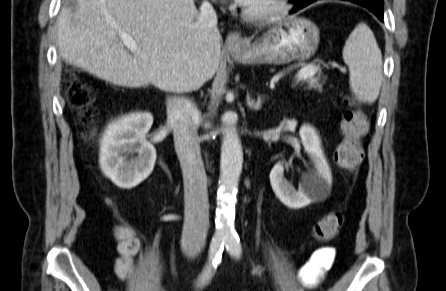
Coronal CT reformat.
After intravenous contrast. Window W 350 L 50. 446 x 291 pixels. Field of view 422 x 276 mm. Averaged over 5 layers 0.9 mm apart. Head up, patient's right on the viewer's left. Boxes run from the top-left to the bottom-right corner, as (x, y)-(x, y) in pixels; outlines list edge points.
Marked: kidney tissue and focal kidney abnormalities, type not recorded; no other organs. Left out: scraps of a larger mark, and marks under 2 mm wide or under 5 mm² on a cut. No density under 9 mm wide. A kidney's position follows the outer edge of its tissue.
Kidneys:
Right kidney tissue: outline (146, 111) (149, 112) (152, 117) (152, 125) (150, 130) (144, 136) (150, 145) (155, 149) (156, 160) (153, 171) (149, 175) (149, 177) (136, 187) (128, 190) (118, 187) (114, 184) (109, 178) (105, 176) (102, 171) (100, 165) (102, 136) (106, 128) (115, 120) (134, 112). Left kidney tissue: in two parts, outline (277, 162) (282, 162) (285, 167) (286, 179) (295, 188) (301, 188) (304, 191) (306, 196) (312, 201) (308, 206) (306, 206) (303, 209) (289, 209) (276, 197) (270, 182) (270, 174) (274, 165) and outline (304, 125) (309, 125) (313, 127) (319, 135) (321, 142) (321, 148) (330, 169) (331, 183) (328, 183) (320, 174) (315, 174) (312, 172) (309, 172) (310, 168) (313, 166) (313, 163) (307, 153) (305, 152) (300, 137) (300, 130).
The left kidney has a lesion of 31 x 26 mm, lateral lower pole, at (299, 170)-(332, 204); mean about 10 HU, lower than the kidney tissue beside it (about 105 HU).